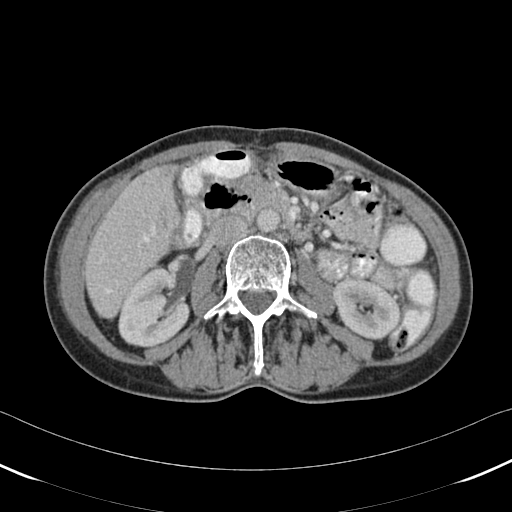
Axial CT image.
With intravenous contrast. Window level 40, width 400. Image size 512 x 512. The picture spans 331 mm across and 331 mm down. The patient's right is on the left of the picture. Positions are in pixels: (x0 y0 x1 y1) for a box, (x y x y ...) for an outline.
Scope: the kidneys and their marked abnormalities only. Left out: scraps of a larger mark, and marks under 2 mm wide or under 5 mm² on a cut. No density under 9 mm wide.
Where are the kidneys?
Right kidney tissue: outline (156 268 165 269 169 272 170 276 169 285 166 288 164 288 161 292 162 296 166 299 164 311 168 311 175 303 184 300 186 304 189 306 189 316 187 317 186 323 181 327 178 333 175 336 171 337 170 339 168 339 166 342 148 346 133 345 132 343 128 343 121 336 121 332 119 331 119 319 121 318 122 306 124 305 125 297 127 296 130 289 135 285 135 283 138 280 140 280 145 274), cut through its mid portion. Left kidney tissue: outline (353 278 359 278 360 280 367 280 368 282 374 283 375 285 381 286 389 294 393 295 393 298 398 302 398 325 384 339 371 340 365 339 364 337 360 337 358 334 353 333 350 329 346 328 345 324 340 319 339 310 337 309 336 305 337 286 340 283 344 282 345 280 352 280); the slice crosses its lower pole.
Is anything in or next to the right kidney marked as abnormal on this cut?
None to list on this cut.
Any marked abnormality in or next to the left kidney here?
No. The left kidney shows no marked focal abnormality here.